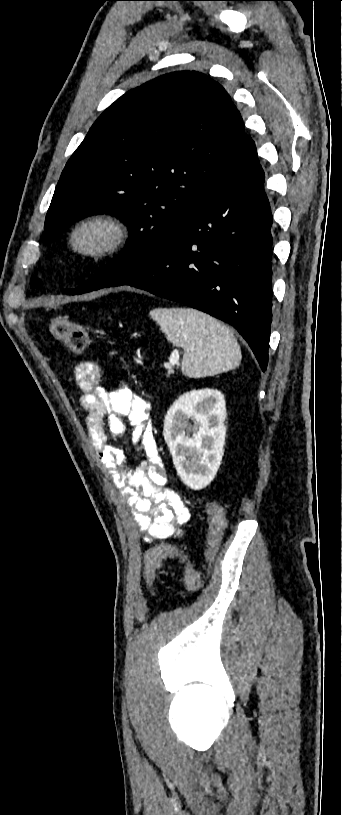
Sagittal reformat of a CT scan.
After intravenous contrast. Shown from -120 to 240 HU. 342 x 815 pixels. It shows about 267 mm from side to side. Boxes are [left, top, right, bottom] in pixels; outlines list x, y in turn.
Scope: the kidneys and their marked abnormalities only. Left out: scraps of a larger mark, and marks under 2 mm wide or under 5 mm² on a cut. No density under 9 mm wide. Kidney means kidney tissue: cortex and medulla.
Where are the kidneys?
The left renal parenchyma is at [161, 386, 229, 493].
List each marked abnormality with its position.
No abnormality is recorded in the left kidney on this cut.